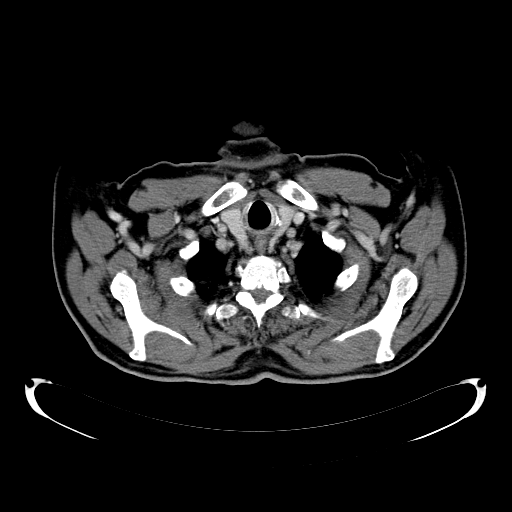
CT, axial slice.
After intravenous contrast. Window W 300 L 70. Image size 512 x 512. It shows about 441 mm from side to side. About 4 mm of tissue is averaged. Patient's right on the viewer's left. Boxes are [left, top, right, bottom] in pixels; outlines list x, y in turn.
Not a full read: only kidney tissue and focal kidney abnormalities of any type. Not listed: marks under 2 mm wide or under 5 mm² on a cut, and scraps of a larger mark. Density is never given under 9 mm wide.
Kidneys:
No kidney is on this slice, which lies roughly 26 cm above the level of the kidneys.